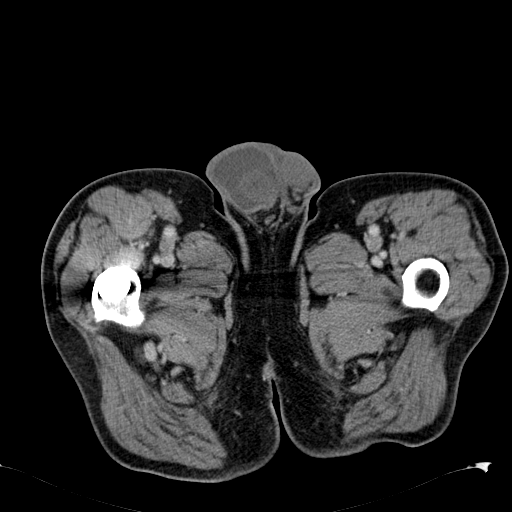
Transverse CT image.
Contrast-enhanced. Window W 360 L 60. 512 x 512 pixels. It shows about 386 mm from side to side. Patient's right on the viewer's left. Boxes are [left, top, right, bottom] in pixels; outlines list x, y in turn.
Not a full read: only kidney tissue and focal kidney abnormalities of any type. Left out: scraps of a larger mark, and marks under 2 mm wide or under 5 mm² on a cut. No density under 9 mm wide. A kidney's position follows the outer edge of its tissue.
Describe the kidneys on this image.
No kidney is on this slice, which lies roughly 23 cm below the level of the kidney.